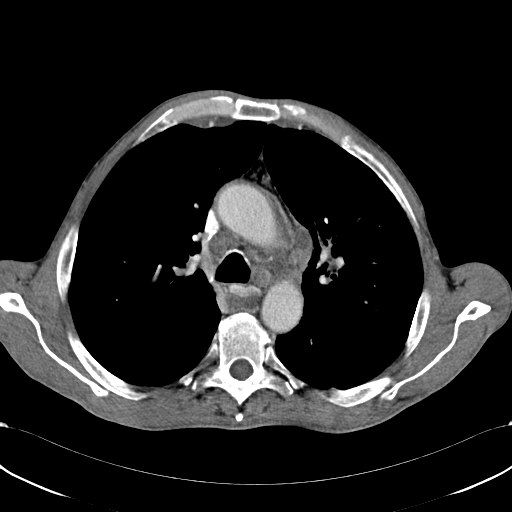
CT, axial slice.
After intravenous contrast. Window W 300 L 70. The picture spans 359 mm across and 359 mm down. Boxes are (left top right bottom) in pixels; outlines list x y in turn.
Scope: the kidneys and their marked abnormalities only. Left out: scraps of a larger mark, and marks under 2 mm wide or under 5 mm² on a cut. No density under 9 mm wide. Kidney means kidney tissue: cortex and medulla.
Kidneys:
No kidney is on this slice, which lies about 22 cm above the level of the kidney.